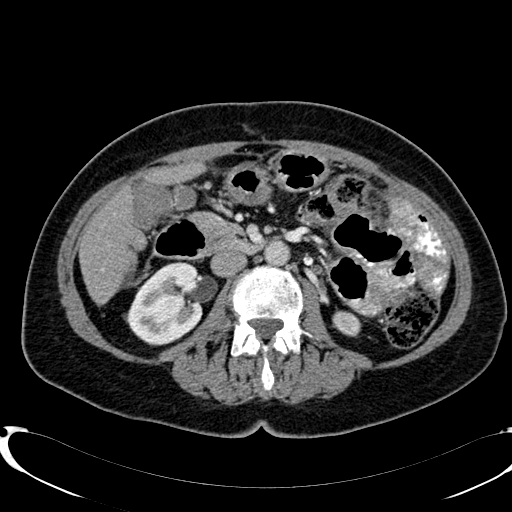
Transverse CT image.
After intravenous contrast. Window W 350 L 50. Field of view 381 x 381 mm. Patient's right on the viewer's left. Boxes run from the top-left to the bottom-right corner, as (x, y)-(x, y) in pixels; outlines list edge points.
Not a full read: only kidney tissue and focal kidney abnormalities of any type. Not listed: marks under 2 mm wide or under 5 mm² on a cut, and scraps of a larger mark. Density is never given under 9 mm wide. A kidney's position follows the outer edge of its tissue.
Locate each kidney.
Right kidney (126, 261)-(204, 347). Left kidney (331, 308)-(363, 339), at the level of its lower third.
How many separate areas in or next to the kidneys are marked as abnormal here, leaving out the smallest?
None.
No focal abnormality is marked in either kidney on this image.